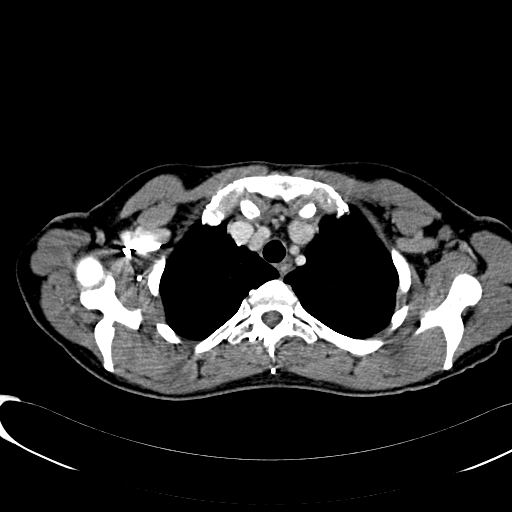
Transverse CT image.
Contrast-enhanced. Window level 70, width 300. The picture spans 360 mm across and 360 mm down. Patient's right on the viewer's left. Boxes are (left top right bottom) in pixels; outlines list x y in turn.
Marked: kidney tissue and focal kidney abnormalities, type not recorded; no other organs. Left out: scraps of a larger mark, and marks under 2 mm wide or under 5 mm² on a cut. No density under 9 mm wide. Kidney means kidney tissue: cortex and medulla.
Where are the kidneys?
This slice is about 21 cm above the level of the kidneys and shows no kidney.
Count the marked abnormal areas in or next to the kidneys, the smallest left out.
None.